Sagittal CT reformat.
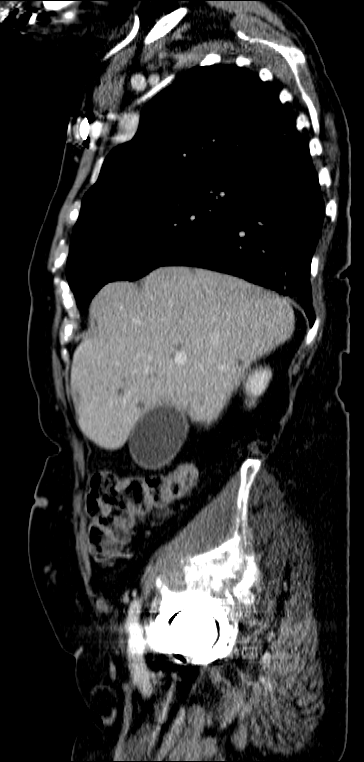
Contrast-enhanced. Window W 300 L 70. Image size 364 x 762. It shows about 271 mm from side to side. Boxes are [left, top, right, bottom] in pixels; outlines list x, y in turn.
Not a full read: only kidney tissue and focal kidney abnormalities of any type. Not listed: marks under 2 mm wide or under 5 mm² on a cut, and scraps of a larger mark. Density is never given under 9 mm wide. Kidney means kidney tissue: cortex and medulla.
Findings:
Right kidney tissue: outline [264, 366, 268, 366, 270, 368, 272, 372, 272, 378, 270, 380, 265, 392, 256, 400, 256, 403, 251, 407, 247, 403, 249, 399, 249, 397, 243, 392, 243, 381, 245, 381, 247, 379, 248, 375, 251, 371, 258, 367, 263, 367].
No focal abnormality is marked in the right kidney on this image.